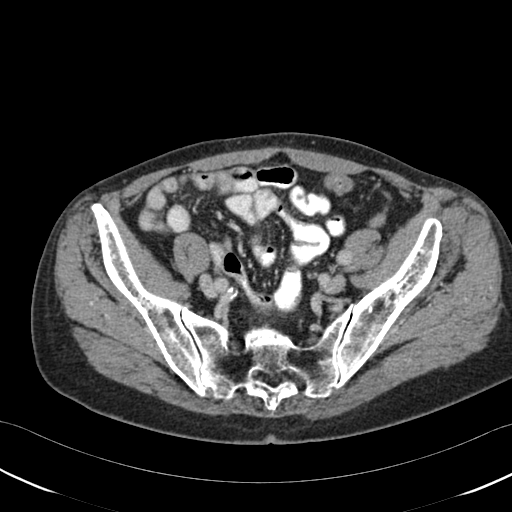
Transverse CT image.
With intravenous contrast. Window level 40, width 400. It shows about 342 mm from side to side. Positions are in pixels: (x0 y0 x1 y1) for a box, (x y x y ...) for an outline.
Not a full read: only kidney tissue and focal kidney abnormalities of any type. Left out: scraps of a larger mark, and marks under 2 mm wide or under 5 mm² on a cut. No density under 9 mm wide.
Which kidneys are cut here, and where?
This slice is about 7 cm below the level of the kidneys and shows no kidney.
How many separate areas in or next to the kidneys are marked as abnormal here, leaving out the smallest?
None.